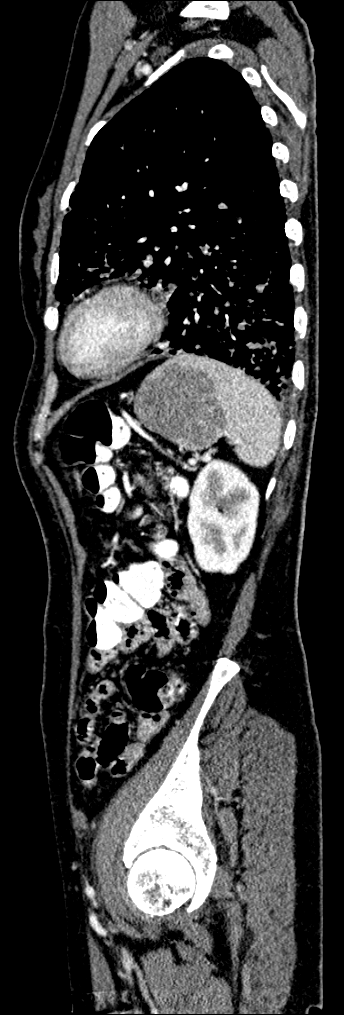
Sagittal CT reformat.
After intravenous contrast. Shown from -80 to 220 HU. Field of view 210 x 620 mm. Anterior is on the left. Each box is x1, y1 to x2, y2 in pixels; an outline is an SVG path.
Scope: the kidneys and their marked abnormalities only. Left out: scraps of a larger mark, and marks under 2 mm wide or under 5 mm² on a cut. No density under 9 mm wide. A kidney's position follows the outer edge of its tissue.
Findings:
Left kidney tissue: outline M212 460H222L232 465H235L250 478V480L256 486L258 493L260 495V503L258 506V519L256 522L255 540L253 542L248 556L237 567L235 571L230 573L219 571H206L197 564L196 556L194 554V547L188 529L189 500L191 497L194 482L201 470L208 462Z.
No lesion is recorded in the left kidney on this cut.